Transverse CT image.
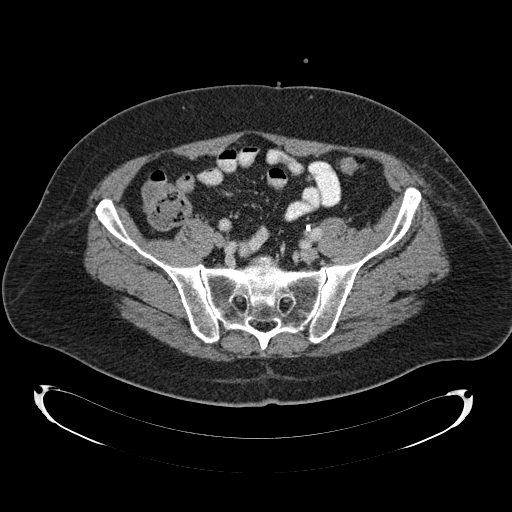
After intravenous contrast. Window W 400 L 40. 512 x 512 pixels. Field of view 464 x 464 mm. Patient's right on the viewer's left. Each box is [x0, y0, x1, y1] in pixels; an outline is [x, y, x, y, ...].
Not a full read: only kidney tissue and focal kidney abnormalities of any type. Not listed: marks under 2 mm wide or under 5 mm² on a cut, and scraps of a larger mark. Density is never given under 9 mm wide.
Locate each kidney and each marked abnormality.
The slice lies below the level of the kidneys, by roughly 10 cm; no kidney tissue is cut.